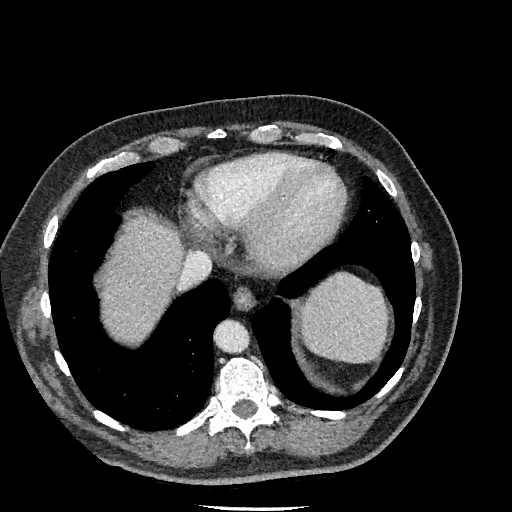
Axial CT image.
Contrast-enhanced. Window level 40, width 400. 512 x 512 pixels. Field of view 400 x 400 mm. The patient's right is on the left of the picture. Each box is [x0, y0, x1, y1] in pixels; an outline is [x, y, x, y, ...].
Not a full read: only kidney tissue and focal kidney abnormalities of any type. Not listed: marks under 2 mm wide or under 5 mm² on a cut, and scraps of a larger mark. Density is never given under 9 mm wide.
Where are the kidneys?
The slice lies above the level of the kidney, by about 3 cm; no kidney tissue is cut.
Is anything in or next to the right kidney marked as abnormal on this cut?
No.
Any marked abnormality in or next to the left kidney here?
No.